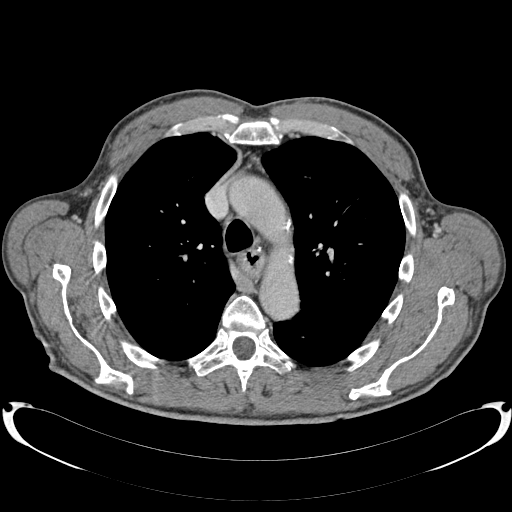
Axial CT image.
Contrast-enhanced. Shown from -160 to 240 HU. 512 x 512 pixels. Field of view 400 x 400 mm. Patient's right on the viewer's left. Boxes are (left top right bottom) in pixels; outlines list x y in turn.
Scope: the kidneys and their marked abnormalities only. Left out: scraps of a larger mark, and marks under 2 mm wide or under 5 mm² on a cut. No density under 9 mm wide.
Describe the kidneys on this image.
This slice is roughly 14 cm above the level of the kidneys and shows no kidney.